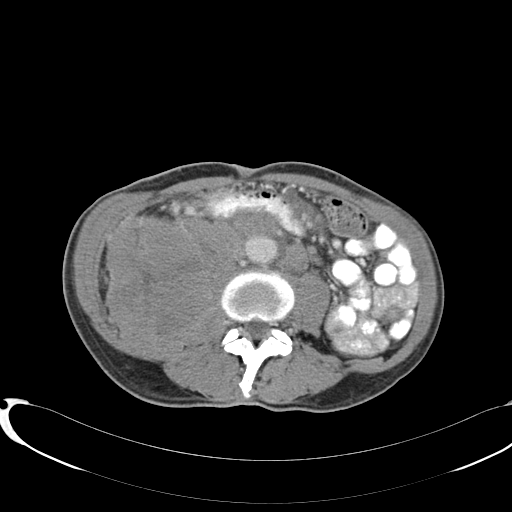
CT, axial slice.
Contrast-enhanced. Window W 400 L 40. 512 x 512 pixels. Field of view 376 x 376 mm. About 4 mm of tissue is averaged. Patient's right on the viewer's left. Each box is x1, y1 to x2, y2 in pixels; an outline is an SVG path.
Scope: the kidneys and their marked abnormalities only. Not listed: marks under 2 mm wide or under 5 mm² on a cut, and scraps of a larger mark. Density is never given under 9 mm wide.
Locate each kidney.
The slice lies below the level of the kidneys, by less than 3 cm; no kidney tissue is cut.
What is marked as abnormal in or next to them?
None.